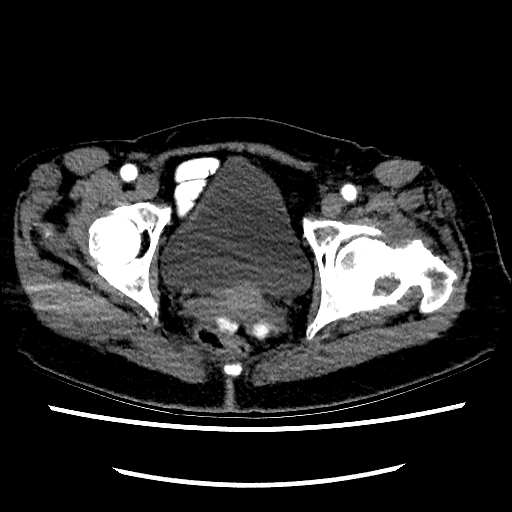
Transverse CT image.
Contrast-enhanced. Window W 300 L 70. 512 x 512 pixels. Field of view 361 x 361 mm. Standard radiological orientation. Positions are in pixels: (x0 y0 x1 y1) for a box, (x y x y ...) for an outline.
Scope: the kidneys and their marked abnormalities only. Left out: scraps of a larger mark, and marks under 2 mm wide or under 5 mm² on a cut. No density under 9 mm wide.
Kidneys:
No kidney is on this slice, which lies about 13 cm below the level of the kidneys.